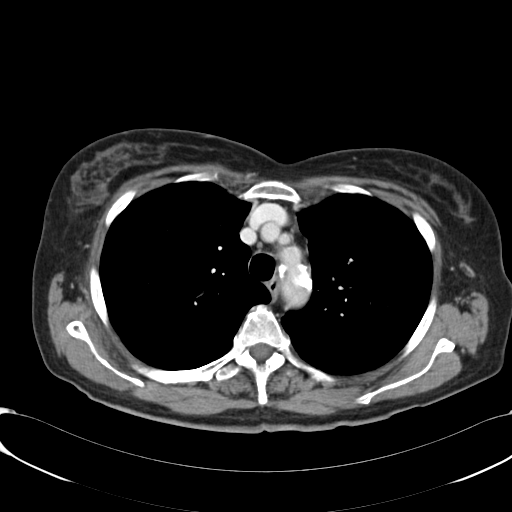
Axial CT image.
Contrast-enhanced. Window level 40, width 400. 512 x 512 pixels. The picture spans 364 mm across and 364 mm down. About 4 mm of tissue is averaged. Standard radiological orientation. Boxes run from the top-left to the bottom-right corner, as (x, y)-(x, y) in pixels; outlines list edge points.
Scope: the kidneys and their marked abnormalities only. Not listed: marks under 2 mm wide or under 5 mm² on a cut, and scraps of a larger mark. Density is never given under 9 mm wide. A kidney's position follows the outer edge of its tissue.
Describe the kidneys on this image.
No kidney is on this slice, which lies roughly 21 cm above the level of the kidneys.